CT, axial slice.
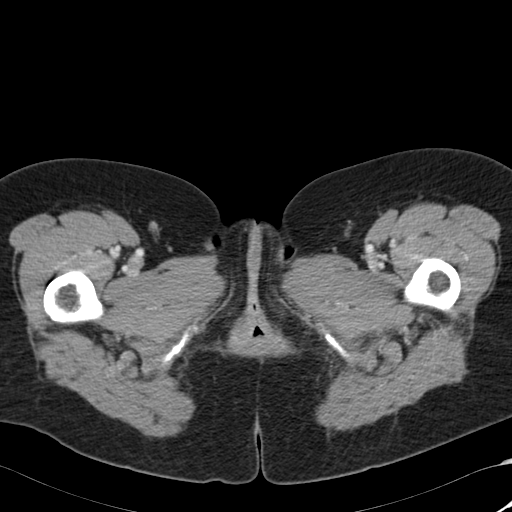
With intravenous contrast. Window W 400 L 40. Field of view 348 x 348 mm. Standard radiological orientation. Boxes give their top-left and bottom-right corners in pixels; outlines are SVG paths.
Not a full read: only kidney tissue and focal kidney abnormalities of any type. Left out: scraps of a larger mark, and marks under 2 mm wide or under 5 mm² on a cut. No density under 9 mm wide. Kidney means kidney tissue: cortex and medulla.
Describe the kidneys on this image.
No kidney is on this slice, which lies roughly 20 cm below the level of the kidneys.